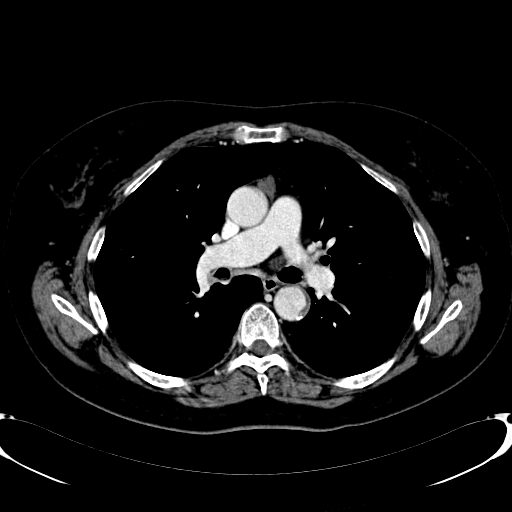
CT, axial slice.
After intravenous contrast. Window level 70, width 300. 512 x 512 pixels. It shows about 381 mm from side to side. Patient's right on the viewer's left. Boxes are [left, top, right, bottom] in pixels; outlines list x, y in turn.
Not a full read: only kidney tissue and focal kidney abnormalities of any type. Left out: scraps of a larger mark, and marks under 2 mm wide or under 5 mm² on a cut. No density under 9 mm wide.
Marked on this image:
The slice lies above the level of the kidney, by about 14 cm; no kidney tissue is cut.